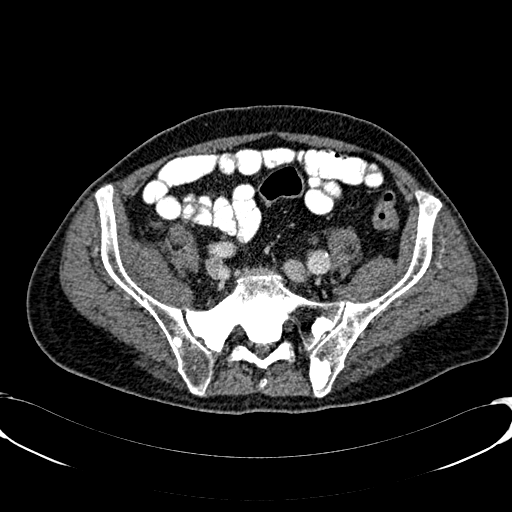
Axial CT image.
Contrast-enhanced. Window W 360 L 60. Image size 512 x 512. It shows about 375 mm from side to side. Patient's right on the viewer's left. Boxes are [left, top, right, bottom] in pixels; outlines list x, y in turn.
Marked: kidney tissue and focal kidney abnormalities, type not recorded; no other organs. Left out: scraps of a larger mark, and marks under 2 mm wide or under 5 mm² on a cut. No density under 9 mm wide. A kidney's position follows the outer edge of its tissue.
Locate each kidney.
No kidney is on this slice, which lies about 9 cm below the level of the kidneys.
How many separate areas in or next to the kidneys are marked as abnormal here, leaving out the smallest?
None.